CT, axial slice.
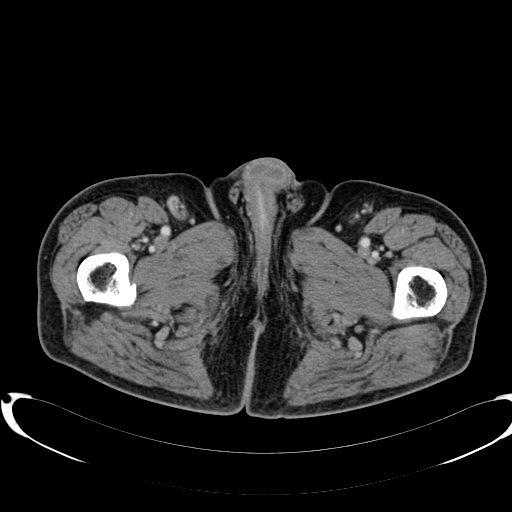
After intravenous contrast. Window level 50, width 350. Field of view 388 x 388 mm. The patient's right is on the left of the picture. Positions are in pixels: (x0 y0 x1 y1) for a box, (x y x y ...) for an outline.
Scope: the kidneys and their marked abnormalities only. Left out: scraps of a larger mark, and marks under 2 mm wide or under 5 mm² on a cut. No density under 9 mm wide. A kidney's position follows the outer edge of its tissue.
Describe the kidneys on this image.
This slice is roughly 23 cm below the level of the kidneys and shows no kidney.